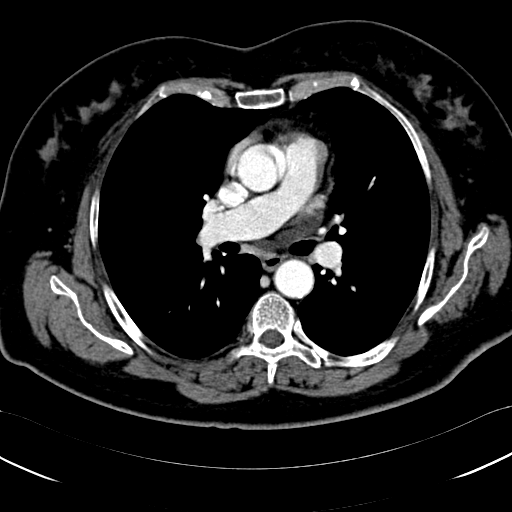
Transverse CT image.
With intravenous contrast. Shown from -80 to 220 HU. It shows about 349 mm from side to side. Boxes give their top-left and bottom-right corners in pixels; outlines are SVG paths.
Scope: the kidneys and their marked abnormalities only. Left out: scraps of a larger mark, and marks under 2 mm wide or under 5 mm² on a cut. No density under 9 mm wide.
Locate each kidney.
This slice is roughly 11 cm above the level of the kidneys and shows no kidney.
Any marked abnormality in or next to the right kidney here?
No.
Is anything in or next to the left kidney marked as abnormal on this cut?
No.